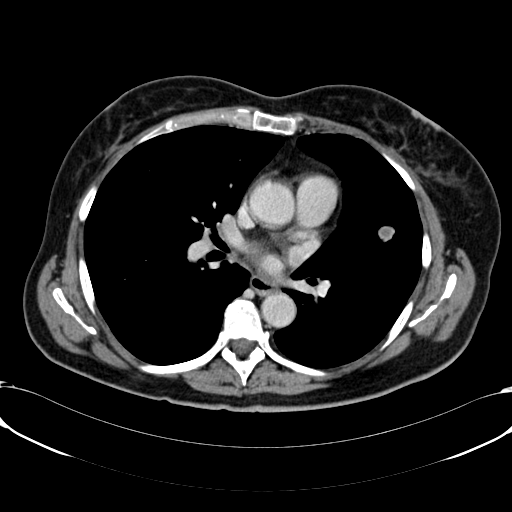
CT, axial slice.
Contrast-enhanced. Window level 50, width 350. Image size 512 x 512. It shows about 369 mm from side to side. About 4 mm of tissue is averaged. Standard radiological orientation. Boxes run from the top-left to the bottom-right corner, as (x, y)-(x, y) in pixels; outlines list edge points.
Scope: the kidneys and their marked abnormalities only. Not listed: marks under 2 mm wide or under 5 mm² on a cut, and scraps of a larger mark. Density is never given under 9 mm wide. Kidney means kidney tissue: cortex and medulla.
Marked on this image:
This slice is roughly 12 cm above the level of the kidneys and shows no kidney.